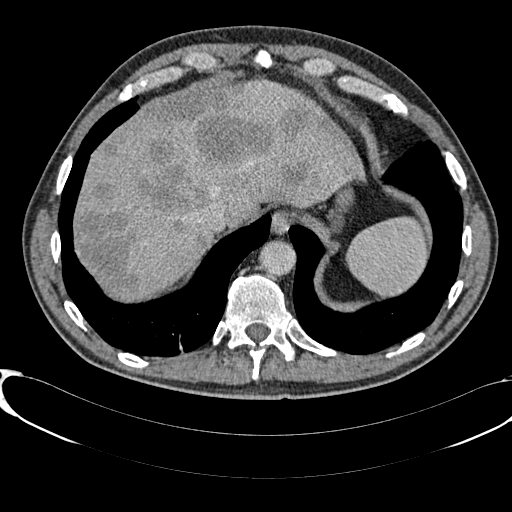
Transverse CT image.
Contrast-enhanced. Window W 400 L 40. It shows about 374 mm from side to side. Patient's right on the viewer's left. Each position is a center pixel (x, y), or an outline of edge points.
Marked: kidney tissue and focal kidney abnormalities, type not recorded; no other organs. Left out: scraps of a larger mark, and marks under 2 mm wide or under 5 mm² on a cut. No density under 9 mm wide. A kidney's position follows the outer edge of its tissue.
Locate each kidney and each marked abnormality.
This slice is roughly 3 cm above the level of the kidneys and shows no kidney.